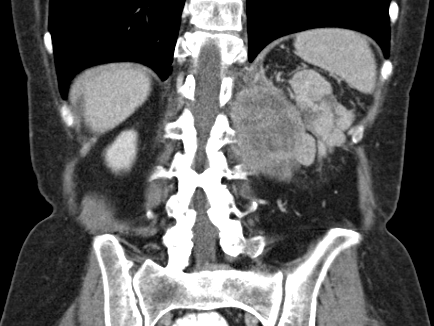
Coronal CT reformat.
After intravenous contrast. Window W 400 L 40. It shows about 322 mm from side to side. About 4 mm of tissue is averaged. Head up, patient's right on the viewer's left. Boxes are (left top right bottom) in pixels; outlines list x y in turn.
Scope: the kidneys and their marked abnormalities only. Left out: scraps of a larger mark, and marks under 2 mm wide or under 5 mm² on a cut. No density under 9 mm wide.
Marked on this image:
Right kidney tissue: (103 128 139 174). No left kidney on this image.